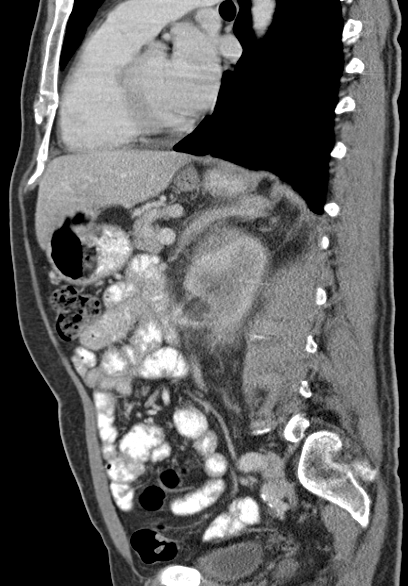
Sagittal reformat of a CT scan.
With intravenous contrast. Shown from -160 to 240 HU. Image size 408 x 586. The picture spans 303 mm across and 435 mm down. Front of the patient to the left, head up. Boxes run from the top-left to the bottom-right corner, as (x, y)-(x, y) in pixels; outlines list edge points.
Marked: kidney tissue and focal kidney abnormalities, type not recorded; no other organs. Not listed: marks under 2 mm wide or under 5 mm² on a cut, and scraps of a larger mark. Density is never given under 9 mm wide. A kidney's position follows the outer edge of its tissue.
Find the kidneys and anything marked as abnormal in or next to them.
Left kidney tissue: outline (237, 229) (245, 231) (263, 249) (271, 264) (270, 281) (266, 292) (266, 296) (252, 310) (249, 330) (242, 335) (234, 337) (229, 342) (226, 349) (218, 349) (213, 340) (211, 332) (187, 310) (187, 274) (190, 263) (196, 257) (204, 252) (223, 246) (225, 242) (229, 240) (237, 238) (239, 236) (236, 232).
The left kidney has an abnormality of 27 mm, anterior part, at (203, 231)-(240, 250); attenuation near 60 HU, lower than the kidney tissue beside it (about 100 HU).